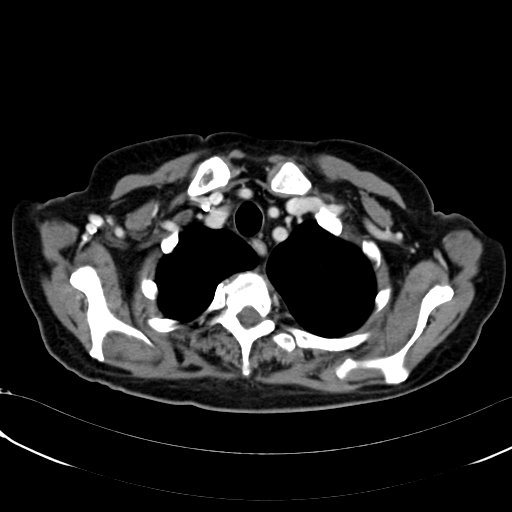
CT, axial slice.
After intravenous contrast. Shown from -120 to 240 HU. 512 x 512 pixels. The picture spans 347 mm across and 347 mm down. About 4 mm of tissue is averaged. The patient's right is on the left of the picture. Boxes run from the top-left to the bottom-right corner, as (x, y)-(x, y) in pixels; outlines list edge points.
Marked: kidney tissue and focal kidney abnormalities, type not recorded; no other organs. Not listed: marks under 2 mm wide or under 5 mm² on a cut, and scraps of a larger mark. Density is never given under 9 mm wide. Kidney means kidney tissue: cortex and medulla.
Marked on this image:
This slice is about 20 cm above the level of the kidneys and shows no kidney.